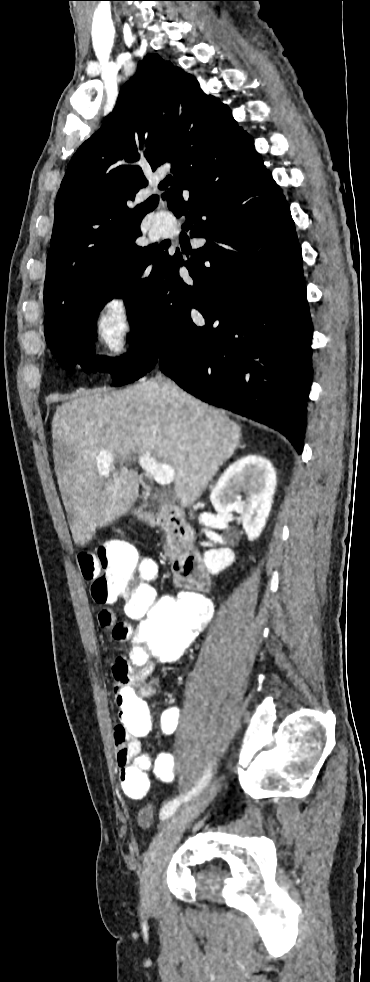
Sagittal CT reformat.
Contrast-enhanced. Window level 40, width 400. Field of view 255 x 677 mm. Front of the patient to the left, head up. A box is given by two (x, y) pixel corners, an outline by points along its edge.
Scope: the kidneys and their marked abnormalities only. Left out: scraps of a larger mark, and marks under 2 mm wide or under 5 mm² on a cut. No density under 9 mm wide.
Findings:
Right kidney tissue: in two parts, outline (211, 548) (230, 548) (232, 550) (234, 556) (233, 562) (226, 569) (224, 569) (217, 575) (211, 575) (206, 570) (203, 564) (204, 552) and outline (248, 454) (261, 454) (271, 463) (276, 471) (276, 489) (274, 492) (273, 501) (271, 503) (270, 515) (261, 534) (255, 540) (250, 540) (244, 533) (244, 530) (238, 521) (238, 514) (236, 512) (226, 512) (224, 510) (219, 510) (213, 506) (212, 501) (210, 499) (213, 488) (223, 473) (232, 464).
The right kidney shows no marked abnormality here.